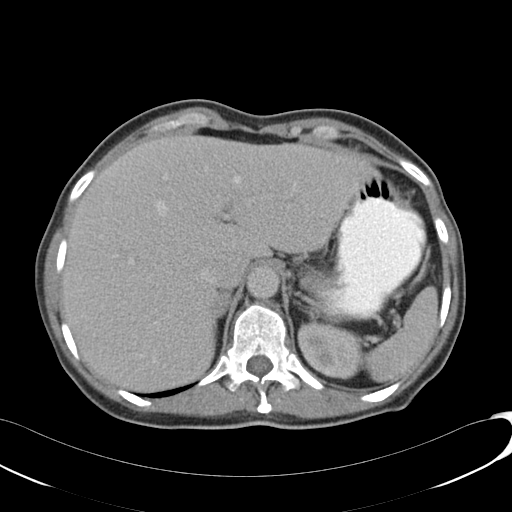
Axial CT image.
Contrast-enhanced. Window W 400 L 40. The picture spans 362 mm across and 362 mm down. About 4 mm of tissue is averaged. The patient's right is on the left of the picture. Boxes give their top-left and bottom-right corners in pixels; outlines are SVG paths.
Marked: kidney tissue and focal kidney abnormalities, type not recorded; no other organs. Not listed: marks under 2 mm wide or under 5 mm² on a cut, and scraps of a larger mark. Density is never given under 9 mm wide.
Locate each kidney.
The right kidney is not seen on this cut. Left kidney tissue: outline M308 325L331 326L342 331L348 332L354 337L359 343L360 355L358 359V367L353 375L348 377H332L325 375L314 369L305 358L298 341L301 329Z, cut through its upper pole.
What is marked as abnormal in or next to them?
No focal abnormality is marked in the left kidney on this image.